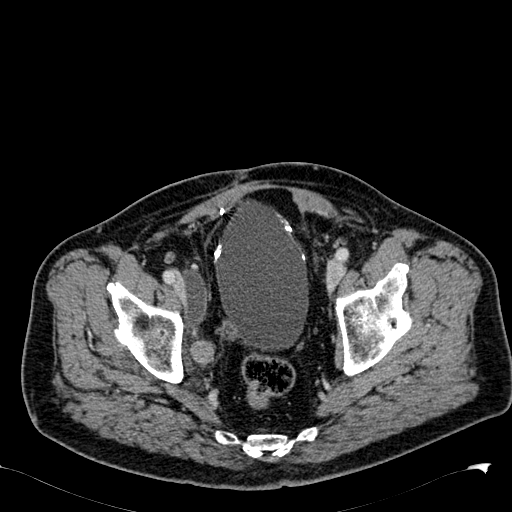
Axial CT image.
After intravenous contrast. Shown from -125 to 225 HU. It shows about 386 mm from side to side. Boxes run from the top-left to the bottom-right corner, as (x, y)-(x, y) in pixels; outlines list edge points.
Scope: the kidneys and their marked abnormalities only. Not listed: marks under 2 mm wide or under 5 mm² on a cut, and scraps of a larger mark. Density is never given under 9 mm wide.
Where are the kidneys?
This slice is about 11 cm below the level of the kidney and shows no kidney.
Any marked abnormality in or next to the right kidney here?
No.
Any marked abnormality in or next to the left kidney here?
No.